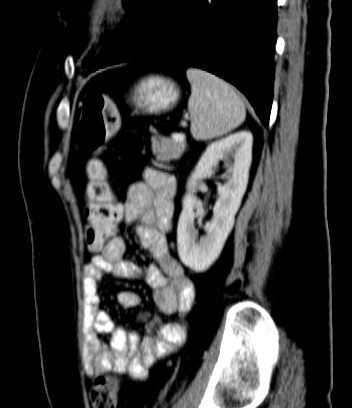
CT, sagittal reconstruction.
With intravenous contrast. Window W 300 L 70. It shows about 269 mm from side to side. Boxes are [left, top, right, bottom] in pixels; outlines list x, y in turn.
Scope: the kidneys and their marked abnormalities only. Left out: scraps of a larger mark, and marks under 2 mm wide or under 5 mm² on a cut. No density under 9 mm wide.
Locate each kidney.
Left kidney tissue: outline [242, 131, 248, 131, 253, 136, 252, 162, 249, 170, 245, 193, 243, 195, 241, 204, 235, 217, 233, 228, 229, 233, 219, 256, 207, 270, 203, 272, 195, 272, 182, 262, 177, 250, 177, 226, 183, 208, 183, 201, 187, 192, 188, 180, 199, 160, 207, 149, 209, 143, 212, 143, 213, 141, 218, 141, 229, 135].
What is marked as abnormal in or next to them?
The left kidney shows no marked focal lesion here.